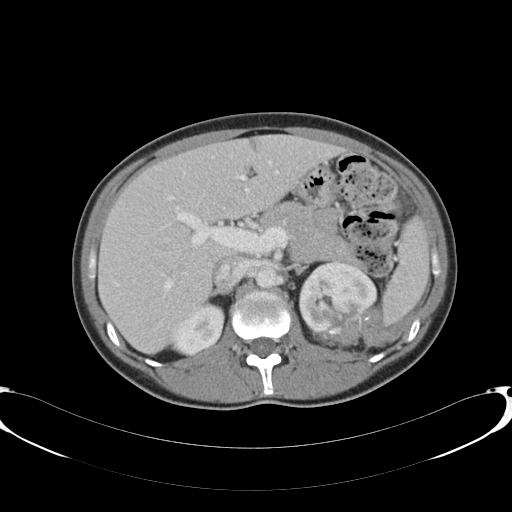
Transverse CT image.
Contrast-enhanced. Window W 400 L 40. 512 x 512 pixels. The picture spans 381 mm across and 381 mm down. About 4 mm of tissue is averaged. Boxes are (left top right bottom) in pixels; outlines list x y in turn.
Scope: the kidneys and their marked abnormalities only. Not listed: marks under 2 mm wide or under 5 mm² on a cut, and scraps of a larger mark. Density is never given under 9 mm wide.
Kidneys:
The right renal parenchyma is at (172 304 225 356), cut through its upper third. Left kidney tissue: outline (325 264 348 264 357 268 370 279 375 287 376 296 373 304 364 313 358 314 351 312 337 312 336 316 330 319 332 322 331 327 322 332 321 334 315 334 316 333 308 327 302 315 300 308 300 295 306 281 318 267).
The left kidney has an abnormality of 67 x 30 mm, posterolateral part, outline (369 308 377 308 380 310 383 318 383 324 385 326 387 326 394 322 409 323 408 327 400 336 383 347 368 347 361 337 359 338 358 343 353 345 342 345 335 342 334 342 330 345 323 338 320 337 321 332 331 326 332 323 330 318 335 316 336 312 352 312 360 314 364 313); about 75 HU inside, lower than the kidney tissue beside it (about 120 HU).
No focal abnormality is marked in the right kidney on this image.